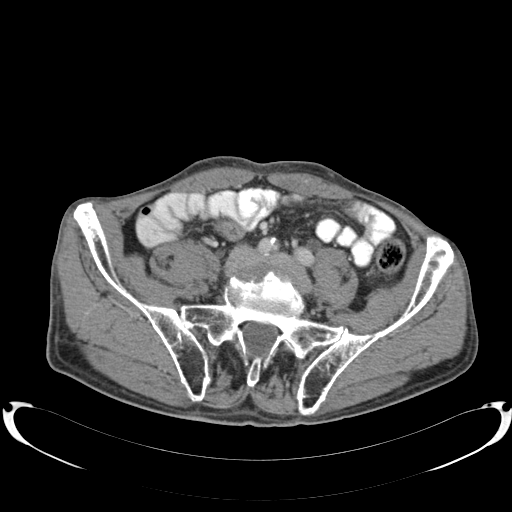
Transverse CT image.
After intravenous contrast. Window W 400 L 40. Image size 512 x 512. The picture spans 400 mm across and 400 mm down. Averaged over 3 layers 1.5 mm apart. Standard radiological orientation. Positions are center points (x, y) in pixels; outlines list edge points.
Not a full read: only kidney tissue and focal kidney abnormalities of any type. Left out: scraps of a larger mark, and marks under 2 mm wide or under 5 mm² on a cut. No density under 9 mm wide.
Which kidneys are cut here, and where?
No kidney is on this slice, which lies roughly 5 cm below the level of the kidneys.
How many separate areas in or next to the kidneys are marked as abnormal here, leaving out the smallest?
None.